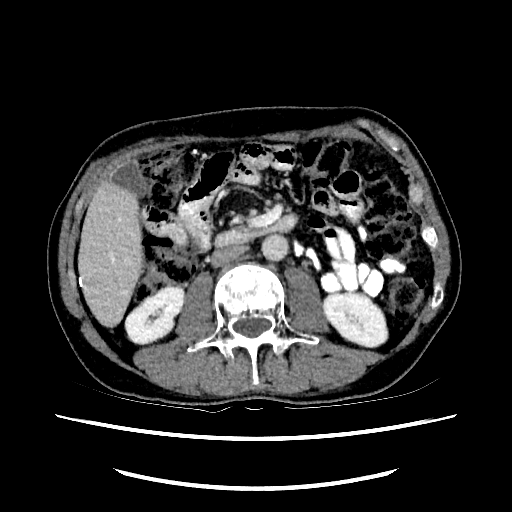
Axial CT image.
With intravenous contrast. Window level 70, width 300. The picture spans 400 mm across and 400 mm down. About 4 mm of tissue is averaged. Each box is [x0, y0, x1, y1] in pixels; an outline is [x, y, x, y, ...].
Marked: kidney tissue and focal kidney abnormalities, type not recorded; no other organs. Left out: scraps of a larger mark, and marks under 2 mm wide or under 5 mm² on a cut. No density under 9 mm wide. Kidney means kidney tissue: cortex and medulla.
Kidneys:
Right kidney [123, 287, 186, 346], cut through its lower third. The left renal parenchyma is at [323, 292, 390, 348]; the slice crosses its lower third.
No focal abnormality is marked in either kidney on this image.